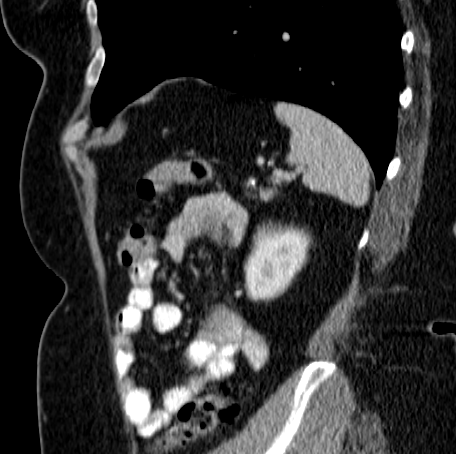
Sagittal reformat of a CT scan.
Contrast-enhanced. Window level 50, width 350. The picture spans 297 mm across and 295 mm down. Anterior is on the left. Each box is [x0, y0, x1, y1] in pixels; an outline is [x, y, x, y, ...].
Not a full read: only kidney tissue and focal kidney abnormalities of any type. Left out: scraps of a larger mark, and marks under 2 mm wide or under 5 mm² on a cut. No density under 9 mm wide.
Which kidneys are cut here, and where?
Left kidney tissue: outline [284, 228, 300, 230, 308, 237, 309, 246, 305, 263, 292, 282, 283, 292, 266, 301, 254, 300, 249, 296, 247, 291, 245, 265, 255, 247, 256, 236, 259, 231, 276, 231].
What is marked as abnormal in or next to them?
The left kidney shows no marked lesion here.